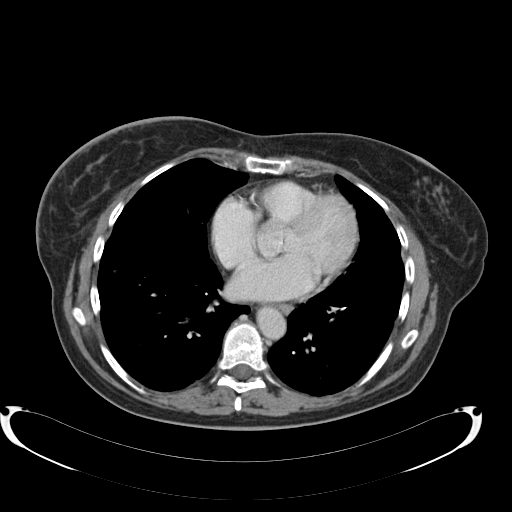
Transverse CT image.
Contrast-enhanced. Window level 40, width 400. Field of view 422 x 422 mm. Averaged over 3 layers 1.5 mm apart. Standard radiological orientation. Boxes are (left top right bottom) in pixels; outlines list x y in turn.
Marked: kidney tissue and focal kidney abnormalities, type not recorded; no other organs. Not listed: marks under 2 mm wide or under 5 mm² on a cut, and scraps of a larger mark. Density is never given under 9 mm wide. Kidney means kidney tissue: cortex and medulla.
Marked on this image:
The slice lies above the level of the kidneys, by about 8 cm; no kidney tissue is cut.